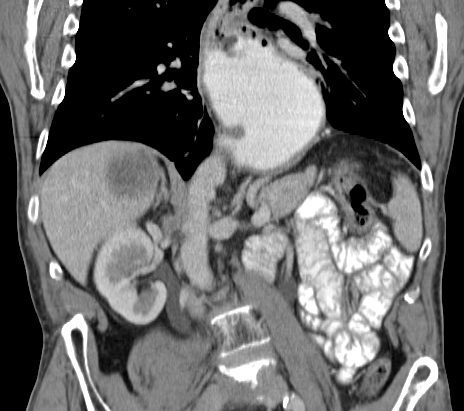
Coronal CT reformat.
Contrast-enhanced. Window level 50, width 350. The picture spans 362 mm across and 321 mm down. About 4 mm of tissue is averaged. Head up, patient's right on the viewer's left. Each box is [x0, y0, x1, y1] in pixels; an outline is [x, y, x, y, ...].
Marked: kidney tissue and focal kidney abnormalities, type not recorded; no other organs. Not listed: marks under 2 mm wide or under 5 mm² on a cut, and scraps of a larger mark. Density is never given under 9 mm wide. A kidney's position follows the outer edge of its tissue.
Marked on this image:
The right renal parenchyma is at [92, 224, 169, 327]. The left kidney is not seen on this cut.
The right kidney shows no marked focal lesion here.